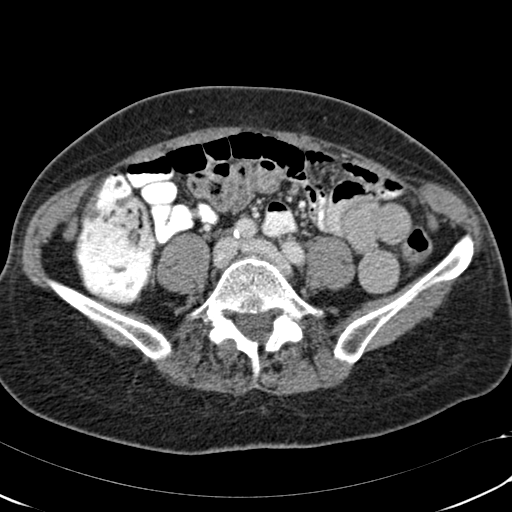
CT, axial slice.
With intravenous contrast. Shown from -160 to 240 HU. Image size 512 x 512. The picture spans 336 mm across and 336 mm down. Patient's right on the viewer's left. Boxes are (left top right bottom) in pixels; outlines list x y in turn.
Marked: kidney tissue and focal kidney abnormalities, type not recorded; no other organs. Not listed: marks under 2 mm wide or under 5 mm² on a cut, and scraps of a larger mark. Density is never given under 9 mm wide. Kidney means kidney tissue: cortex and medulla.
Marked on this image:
No kidney is on this slice, which lies about 3 cm below the level of the kidneys.